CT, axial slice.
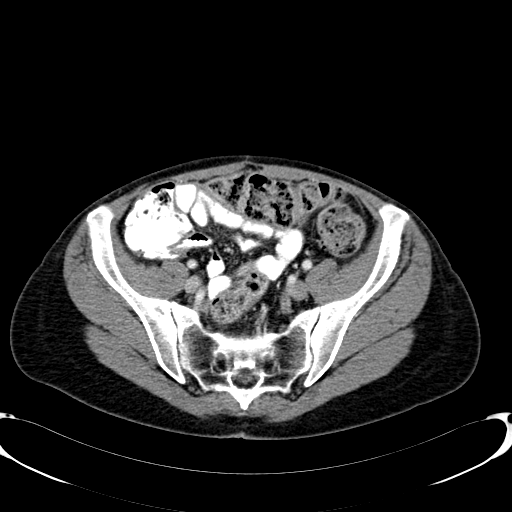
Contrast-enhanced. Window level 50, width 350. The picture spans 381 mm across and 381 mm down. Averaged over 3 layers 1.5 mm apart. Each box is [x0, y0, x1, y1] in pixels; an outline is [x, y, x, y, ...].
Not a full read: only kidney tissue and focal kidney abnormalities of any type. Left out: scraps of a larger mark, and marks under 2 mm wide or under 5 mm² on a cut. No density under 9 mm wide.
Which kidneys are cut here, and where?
No kidney is on this slice, which lies roughly 10 cm below the level of the kidneys.
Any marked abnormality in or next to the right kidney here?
No.
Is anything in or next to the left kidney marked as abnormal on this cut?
No.